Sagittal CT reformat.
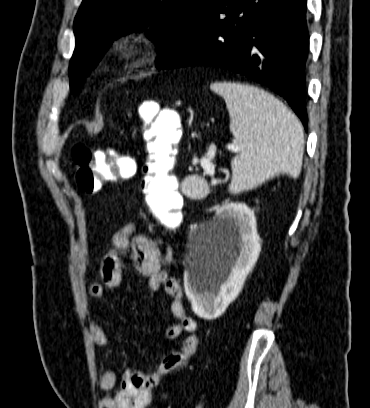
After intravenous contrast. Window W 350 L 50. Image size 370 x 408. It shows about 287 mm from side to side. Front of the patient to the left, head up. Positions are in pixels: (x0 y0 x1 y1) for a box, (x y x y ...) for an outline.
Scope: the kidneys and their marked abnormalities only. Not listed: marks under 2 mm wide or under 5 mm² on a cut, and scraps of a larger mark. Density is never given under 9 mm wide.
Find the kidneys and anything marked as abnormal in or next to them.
Left kidney tissue: outline (227 203 244 203 252 209 255 215 256 225 261 240 261 253 258 256 256 263 238 296 229 305 223 315 217 319 207 321 195 315 192 305 186 295 183 281 185 279 188 271 190 280 189 281 196 290 201 290 203 292 213 292 217 290 226 280 233 266 234 259 240 254 238 238 241 235 231 224 217 216 219 208).
No lesion is recorded in the left kidney on this cut.